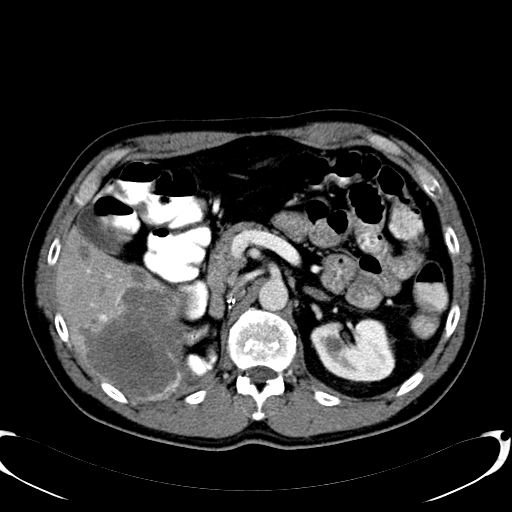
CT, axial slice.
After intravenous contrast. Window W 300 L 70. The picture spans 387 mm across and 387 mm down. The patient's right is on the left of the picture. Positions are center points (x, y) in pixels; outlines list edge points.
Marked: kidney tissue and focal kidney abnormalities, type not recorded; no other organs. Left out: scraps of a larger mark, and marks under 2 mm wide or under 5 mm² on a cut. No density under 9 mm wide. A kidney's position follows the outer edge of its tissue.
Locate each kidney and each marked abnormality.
There is no right kidney. Left kidney tissue: outline (363, 320) (376, 320) (384, 325) (386, 336) (388, 337) (390, 350) (392, 351) (394, 357) (393, 372) (384, 380) (353, 381) (348, 380) (347, 378) (336, 376) (330, 370) (325, 368) (324, 365) (321, 363) (318, 353) (316, 352) (315, 346) (312, 343) (311, 335) (316, 328) (320, 327) (321, 325) (337, 323) (340, 325) (340, 339) (334, 336) (329, 336) (327, 338) (325, 343) (328, 351) (336, 353) (340, 351) (342, 348) (352, 347) (356, 344) (356, 325), at the level of its mid portion.
- Focal lesion of the left kidney, medial part, 14 by 13 mm, at center (333, 344); average density 40 HU, darker than the nearby kidney tissue (about 150 HU).